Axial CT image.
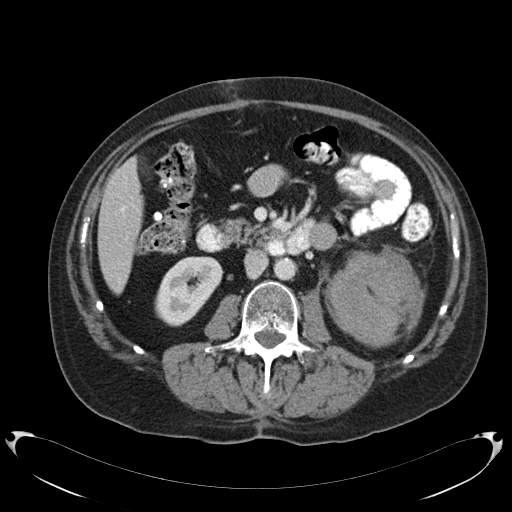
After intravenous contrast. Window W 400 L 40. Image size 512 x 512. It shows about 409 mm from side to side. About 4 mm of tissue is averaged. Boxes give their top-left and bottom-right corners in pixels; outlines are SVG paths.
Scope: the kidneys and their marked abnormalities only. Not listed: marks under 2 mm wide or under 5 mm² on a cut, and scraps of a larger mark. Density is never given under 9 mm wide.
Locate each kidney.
Right kidney x1=154 y1=255 x2=225 y2=327; the slice crosses its lower pole. No left kidney tissue is outlined on this cut, only the focal abnormality.
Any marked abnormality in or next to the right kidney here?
No. The right kidney shows no marked focal abnormality here.
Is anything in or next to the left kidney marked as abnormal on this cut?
Yes. The left kidney has a focal abnormality of 7.9 x 7.5 cm, outline M384 248H389L395 251L410 264L415 275L417 277L418 276L419 288L423 293V302L422 309L419 313L417 321H412L406 318L401 320L396 325L393 331L394 341L390 346H374L358 340L352 333L344 330L336 322L328 305L326 291L327 287L329 289L334 278L342 270L349 258L354 253L370 252L374 254H378Z; attenuation near 55 HU.